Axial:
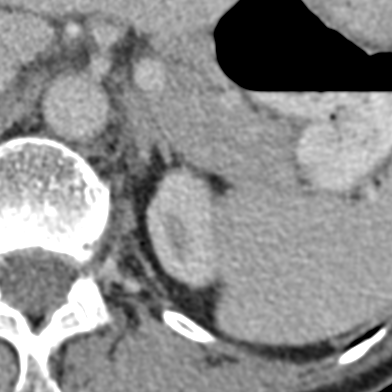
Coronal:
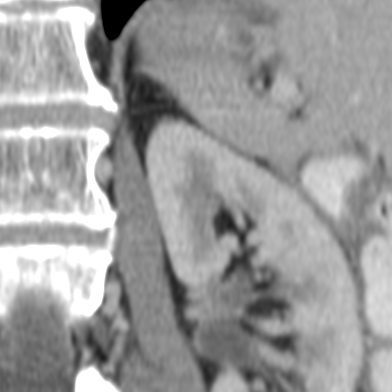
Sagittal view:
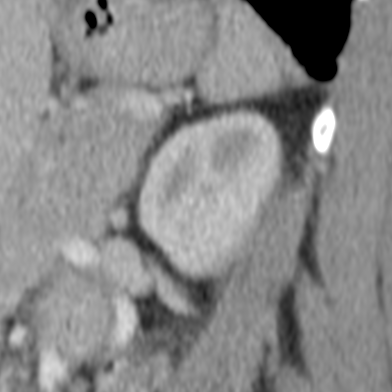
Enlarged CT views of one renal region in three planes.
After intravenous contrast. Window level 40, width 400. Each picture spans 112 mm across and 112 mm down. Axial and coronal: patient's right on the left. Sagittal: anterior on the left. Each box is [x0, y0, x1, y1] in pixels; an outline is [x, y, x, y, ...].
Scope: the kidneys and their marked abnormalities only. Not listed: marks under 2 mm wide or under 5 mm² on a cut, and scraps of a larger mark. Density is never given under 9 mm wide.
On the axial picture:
Left kidney [145, 172, 219, 287], cut through its upper third.
No focal abnormality is marked in the left kidney on this image.
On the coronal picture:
Left kidney tissue: in two parts, outline [164, 120, 183, 120, 219, 145, 228, 147, 237, 155, 252, 162, 299, 199, 326, 227, 338, 253, 349, 267, 355, 290, 363, 360, 356, 391, 294, 391, 296, 378, 289, 353, 292, 349, 290, 346, 292, 338, 284, 332, 279, 322, 279, 316, 287, 311, 285, 304, 281, 297, 268, 292, 266, 289, 266, 284, 272, 281, 265, 277, 259, 268, 255, 252, 253, 228, 248, 222, 230, 214, 220, 215, 217, 218, 216, 224, 218, 233, 222, 239, 234, 243, 228, 246, 225, 250, 224, 264, 221, 270, 223, 275, 217, 278, 210, 286, 189, 286, 179, 281, 172, 270, 172, 255, 167, 246, 157, 207, 147, 180, 148, 147, 159, 123] and [208, 361, 257, 391] (partly outside the picture).
The left kidney shows no marked abnormality here.
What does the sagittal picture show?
Left kidney [137, 110, 283, 280].
The left kidney shows no marked abnormality here.